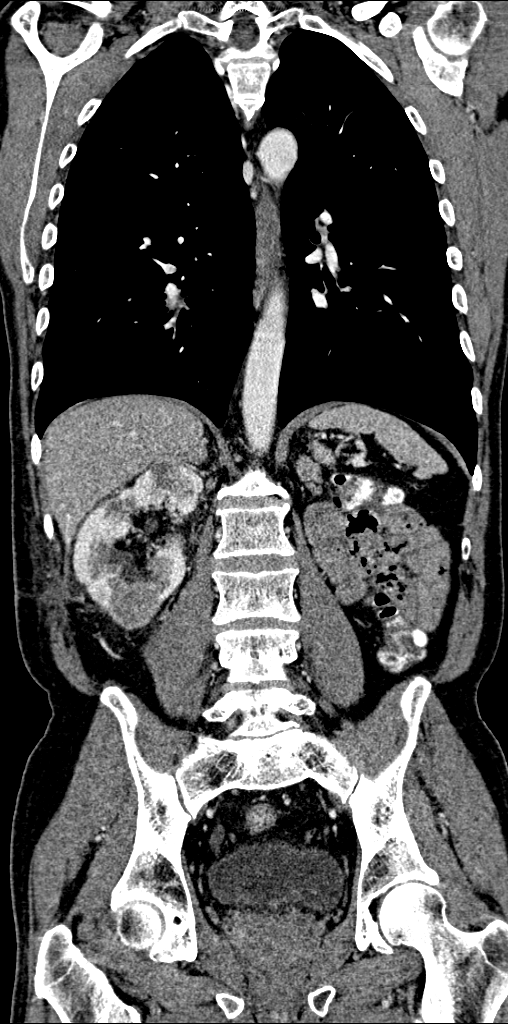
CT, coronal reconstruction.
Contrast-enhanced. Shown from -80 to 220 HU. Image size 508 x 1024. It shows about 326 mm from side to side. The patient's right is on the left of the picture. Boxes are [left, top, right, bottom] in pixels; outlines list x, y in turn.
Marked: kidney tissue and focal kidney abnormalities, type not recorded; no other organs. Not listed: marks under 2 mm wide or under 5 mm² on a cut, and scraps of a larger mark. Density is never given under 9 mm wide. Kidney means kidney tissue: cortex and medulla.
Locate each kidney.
Right kidney tissue: in three parts, outline [174, 457, 180, 458, 185, 462, 188, 467, 192, 471, 197, 473, 203, 481, 203, 488, 200, 493, 197, 506, 189, 515, 183, 515, 175, 507, 168, 507, 163, 503, 155, 503, 149, 506, 146, 511, 137, 516, 129, 525, 126, 531, 121, 536, 110, 543, 110, 558, 117, 565, 120, 576, 115, 578, 112, 581, 112, 584, 108, 587, 112, 590, 112, 593, 109, 604, 110, 609, 106, 609, 98, 604, 88, 590, 76, 578, 76, 572, 73, 568, 73, 553, 76, 547, 79, 532, 83, 528, 88, 517, 105, 499, 114, 497, 124, 490, 130, 488, 150, 469, 155, 477, 154, 480, 157, 482, 157, 484, 165, 489, 167, 489, 171, 485, 173, 480, 169, 477, 166, 471, 173, 464, 173, 462, 169, 459], [120, 573, 151, 584] and outline [165, 542, 167, 542, 168, 549, 170, 551, 174, 551, 177, 549, 181, 549, 185, 554, 185, 571, 184, 572, 184, 579, 182, 582, 179, 583, 175, 592, 169, 598, 159, 603, 159, 597, 163, 590, 170, 585, 170, 580, 168, 578, 171, 573, 169, 568, 170, 563, 165, 561, 162, 557, 156, 557, 156, 553]. There is no left kidney.
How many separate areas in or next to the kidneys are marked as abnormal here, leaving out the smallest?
Three.
Focal lesion of the right kidney, medial part, 52 mm, outline [152, 557, 164, 557, 167, 561, 171, 563, 169, 567, 172, 573, 168, 577, 171, 584, 162, 593, 159, 599, 160, 607, 158, 611, 153, 615, 151, 620, 137, 629, 127, 630, 114, 620, 109, 613, 109, 602, 112, 591, 107, 586, 111, 584, 112, 580, 117, 576, 123, 577, 125, 580, 130, 582, 147, 581, 152, 572, 151, 570, 147, 567, 147, 564, 150, 558]; about 70 HU inside, lower than the kidney tissue beside it (about 145 HU).
Focal lesion of the right kidney, upper pole, 19 mm, at [150, 460, 174, 490]; about 40 HU inside, darker than the nearby kidney tissue (about 110 HU).
Focal lesion of the right kidney, at [166, 533, 186, 552]; seen only at its margin on this cut.